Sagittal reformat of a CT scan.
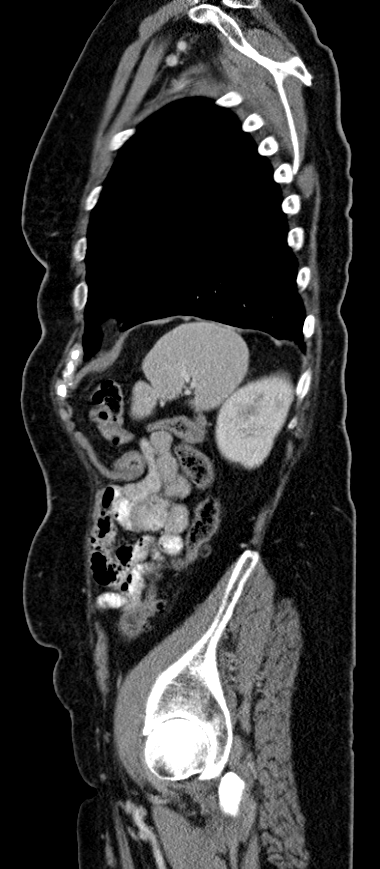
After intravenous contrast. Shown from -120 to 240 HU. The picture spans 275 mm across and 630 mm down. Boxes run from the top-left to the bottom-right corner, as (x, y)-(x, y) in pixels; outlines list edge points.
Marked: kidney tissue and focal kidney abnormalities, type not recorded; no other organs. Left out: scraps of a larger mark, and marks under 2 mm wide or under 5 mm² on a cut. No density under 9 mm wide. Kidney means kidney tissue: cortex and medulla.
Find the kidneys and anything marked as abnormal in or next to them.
Left kidney tissue: (211, 373)-(296, 470).